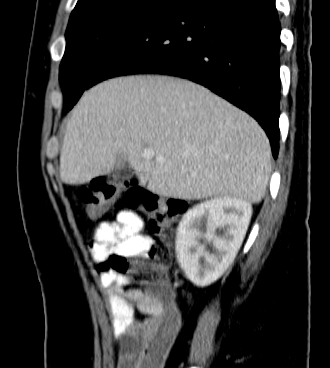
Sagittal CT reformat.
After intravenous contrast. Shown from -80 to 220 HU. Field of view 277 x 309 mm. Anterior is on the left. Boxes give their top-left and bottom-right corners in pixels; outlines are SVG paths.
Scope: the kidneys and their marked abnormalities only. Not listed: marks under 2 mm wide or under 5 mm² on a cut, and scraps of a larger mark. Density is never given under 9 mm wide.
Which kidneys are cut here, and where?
Right kidney tissue: x1=173 y1=195 x2=255 y2=289.
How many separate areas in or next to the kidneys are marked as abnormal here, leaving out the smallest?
None.
No focal lesion is recorded in the right kidney on this cut.